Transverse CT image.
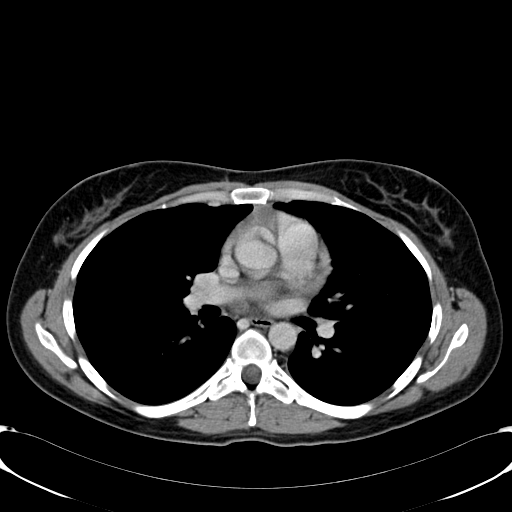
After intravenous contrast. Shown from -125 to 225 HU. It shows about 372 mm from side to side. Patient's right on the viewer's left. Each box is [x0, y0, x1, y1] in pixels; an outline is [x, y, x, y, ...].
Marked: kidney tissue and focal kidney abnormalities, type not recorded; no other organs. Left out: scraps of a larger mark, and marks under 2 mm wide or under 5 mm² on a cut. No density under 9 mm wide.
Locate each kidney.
No kidney is on this slice, which lies roughly 11 cm above the level of the kidneys.
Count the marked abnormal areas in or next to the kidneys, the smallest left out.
None.